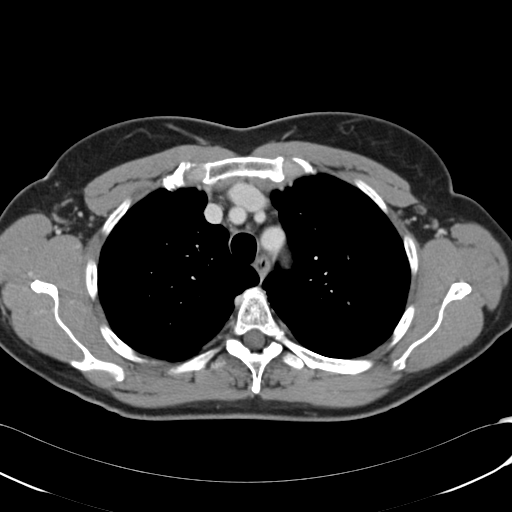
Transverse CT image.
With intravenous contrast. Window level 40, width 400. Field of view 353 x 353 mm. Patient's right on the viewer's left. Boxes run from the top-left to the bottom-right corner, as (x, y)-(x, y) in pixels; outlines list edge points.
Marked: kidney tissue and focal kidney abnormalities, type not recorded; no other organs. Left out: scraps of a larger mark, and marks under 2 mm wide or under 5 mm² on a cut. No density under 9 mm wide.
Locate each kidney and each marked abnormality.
No kidney is on this slice, which lies roughly 21 cm above the level of the kidneys.